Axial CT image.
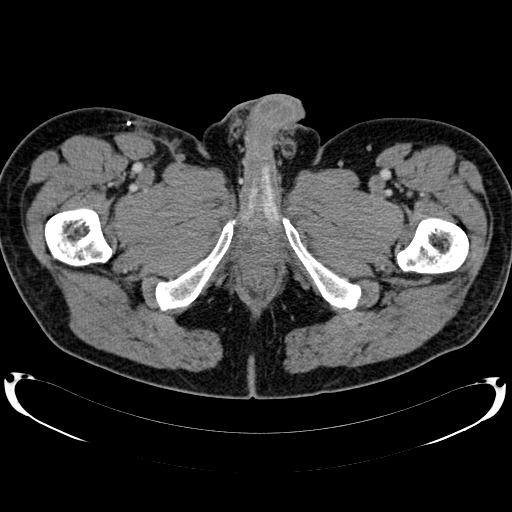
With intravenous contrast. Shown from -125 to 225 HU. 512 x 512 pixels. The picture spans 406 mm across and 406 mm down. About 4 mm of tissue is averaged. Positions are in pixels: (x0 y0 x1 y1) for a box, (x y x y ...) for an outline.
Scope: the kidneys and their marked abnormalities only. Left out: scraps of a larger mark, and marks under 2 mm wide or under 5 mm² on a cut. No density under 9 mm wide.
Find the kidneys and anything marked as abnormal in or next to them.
No kidney is on this slice, which lies roughly 24 cm below the level of the kidneys.